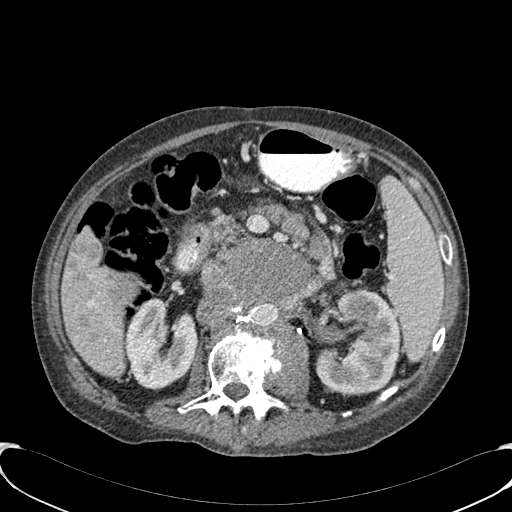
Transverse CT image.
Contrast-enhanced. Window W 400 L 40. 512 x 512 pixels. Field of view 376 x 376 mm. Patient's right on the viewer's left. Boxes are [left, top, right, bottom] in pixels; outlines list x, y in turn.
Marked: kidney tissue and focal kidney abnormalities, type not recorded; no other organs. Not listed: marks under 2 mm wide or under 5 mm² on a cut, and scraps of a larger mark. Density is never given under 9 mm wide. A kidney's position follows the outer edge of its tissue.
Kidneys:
Right kidney [126, 297, 199, 391]; the slice crosses its interpolar region. Left kidney tissue: [315, 289, 401, 395]; the slice crosses its interpolar region.
No focal abnormality is marked in either kidney on this image.